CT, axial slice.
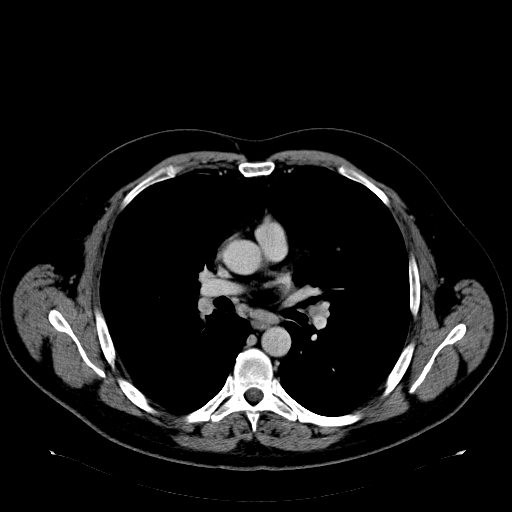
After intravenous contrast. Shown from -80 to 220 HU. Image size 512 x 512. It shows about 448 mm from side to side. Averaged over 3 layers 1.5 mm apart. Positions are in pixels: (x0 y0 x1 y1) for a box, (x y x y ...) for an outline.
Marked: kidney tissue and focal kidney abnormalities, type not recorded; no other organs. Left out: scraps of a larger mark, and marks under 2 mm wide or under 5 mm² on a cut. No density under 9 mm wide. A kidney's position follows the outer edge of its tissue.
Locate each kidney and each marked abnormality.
This slice is about 15 cm above the level of the kidneys and shows no kidney.